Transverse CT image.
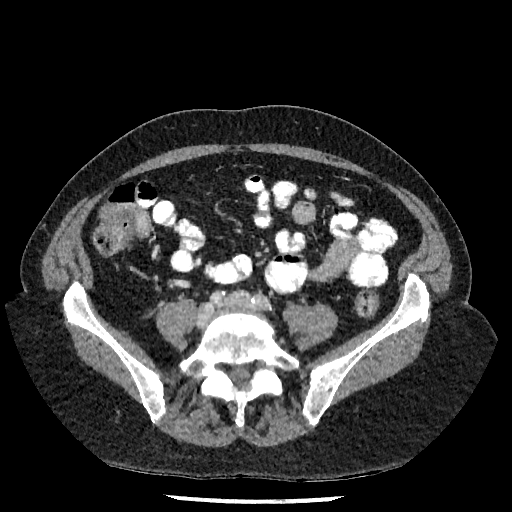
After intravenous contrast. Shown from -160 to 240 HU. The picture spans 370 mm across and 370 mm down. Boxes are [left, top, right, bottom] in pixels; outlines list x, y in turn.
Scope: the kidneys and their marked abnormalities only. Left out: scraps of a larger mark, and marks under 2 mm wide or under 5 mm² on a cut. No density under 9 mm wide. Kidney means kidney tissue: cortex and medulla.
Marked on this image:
This slice is less than 3 cm below the level of the kidneys and shows no kidney.